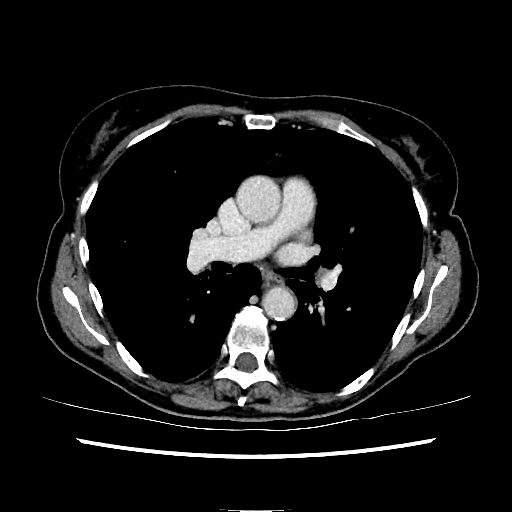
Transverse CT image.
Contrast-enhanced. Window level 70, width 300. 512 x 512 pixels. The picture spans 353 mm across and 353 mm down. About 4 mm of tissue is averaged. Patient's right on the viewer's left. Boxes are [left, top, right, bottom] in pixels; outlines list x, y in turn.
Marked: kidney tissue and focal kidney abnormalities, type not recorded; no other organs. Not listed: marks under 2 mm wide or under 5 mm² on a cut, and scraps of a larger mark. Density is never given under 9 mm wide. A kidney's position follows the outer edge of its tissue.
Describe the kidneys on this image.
This slice is about 14 cm above the level of the kidneys and shows no kidney.